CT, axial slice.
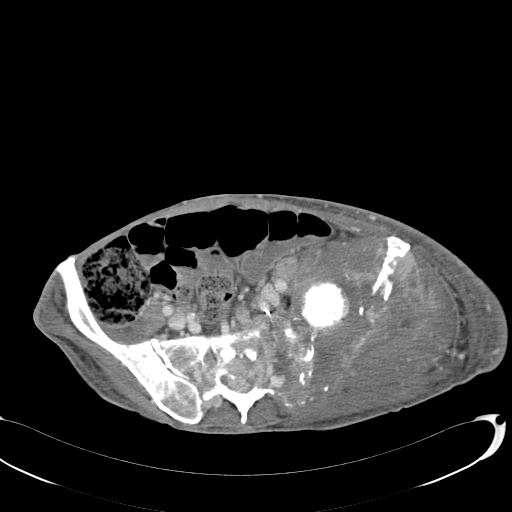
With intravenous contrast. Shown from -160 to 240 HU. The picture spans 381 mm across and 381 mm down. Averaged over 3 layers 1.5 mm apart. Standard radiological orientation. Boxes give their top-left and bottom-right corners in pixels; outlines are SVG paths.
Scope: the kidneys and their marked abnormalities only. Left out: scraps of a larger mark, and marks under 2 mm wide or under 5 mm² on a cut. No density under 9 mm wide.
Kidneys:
The slice lies below the level of the kidney, by about 4 cm; no kidney tissue is cut.